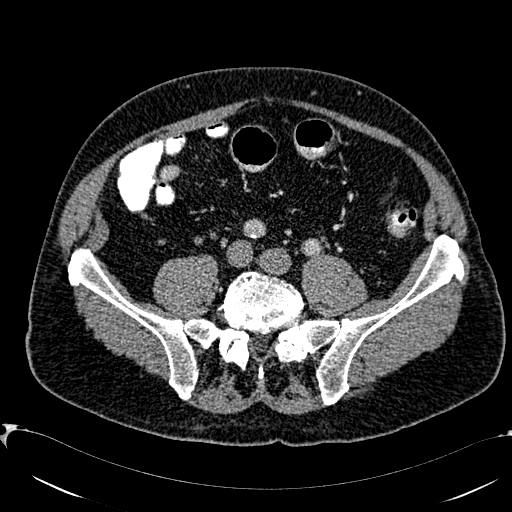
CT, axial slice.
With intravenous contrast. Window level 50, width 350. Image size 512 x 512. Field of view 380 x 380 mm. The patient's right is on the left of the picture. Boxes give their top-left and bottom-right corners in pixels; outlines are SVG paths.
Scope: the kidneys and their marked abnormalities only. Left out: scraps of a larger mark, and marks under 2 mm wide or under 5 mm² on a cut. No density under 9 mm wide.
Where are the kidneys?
The slice lies below the level of the kidney, by about 6 cm; no kidney tissue is cut.
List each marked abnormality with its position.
None.